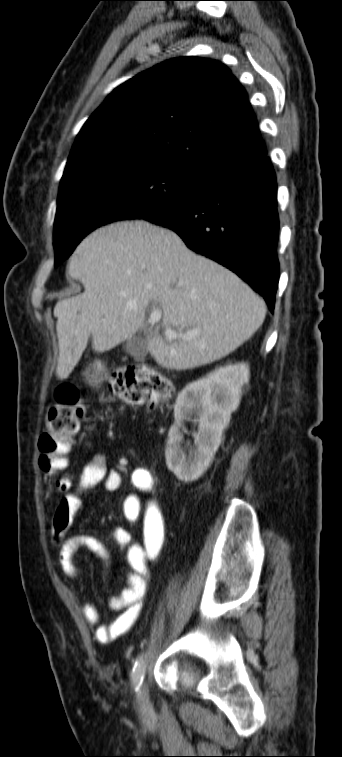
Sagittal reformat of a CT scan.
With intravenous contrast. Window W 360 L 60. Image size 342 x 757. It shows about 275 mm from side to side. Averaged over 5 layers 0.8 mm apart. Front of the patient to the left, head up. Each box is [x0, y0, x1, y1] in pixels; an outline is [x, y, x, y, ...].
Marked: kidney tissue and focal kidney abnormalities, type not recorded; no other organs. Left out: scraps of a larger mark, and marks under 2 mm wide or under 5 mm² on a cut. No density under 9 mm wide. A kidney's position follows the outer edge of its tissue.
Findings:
Right kidney tissue: outline [237, 363, 247, 364, 249, 368, 249, 378, 247, 382, 243, 384, 239, 390, 241, 393, 239, 404, 230, 418, 223, 437, 223, 441, 220, 444, 209, 468, 204, 475, 192, 483, 179, 481, 174, 474, 169, 470, 165, 463, 165, 449, 168, 446, 168, 438, 175, 423, 174, 413, 177, 397, 189, 383, 207, 375, 216, 368, 222, 367, 226, 364].
| Finding | Site and notes | Size | Density | Location |
|---|---|---|---|---|
| focal lesion, right kidney | seen only at its margin on this cut | - | - | [164, 442, 169, 449] |
| focal lesion, right kidney | under 5 mm on this cut | - | - | [171, 458, 178, 465] |
| focal lesion, right kidney | anterior part | 5 mm | - | [185, 390, 192, 398] |
| focal lesion, right kidney | seen only at its margin on this cut | - | - | [216, 396, 223, 403] |
| focal lesion, right kidney | seen only at its margin on this cut | - | - | [238, 381, 252, 395] |